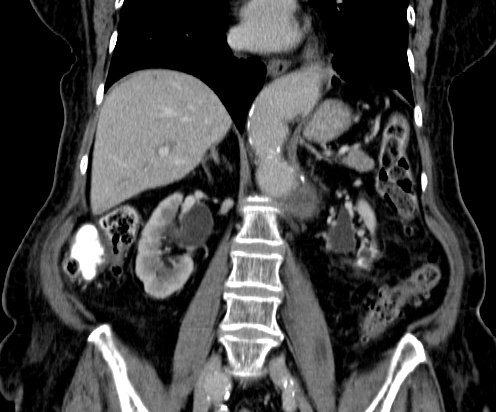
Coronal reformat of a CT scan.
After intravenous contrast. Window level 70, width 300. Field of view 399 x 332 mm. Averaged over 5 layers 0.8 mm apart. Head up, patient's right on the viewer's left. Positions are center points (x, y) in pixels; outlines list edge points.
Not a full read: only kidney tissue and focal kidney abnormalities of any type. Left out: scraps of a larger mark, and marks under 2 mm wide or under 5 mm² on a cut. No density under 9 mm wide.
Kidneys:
Right kidney tissue: outline (174, 192) (180, 192) (181, 202) (173, 220) (163, 237) (162, 259) (164, 265) (167, 267) (171, 264) (171, 260) (179, 254) (188, 253) (193, 259) (193, 270) (183, 287) (178, 292) (167, 299) (153, 298) (149, 296) (145, 290) (143, 282) (136, 274) (138, 245) (142, 233) (158, 205) (166, 197). Left kidney tissue: in two parts, outline (362, 199) (369, 203) (373, 209) (376, 219) (376, 228) (374, 232) (374, 235) (365, 229) (362, 224) (362, 221) (359, 219) (359, 216) (355, 210) (359, 200) and outline (373, 243) (375, 243) (374, 246) (377, 250) (376, 253) (377, 259) (371, 257) (371, 253) (367, 248) (366, 248) (360, 253) (360, 256) (364, 258) (363, 261) (369, 266) (367, 269) (362, 269) (360, 267) (357, 267) (356, 266) (356, 260) (357, 259) (357, 252) (359, 248) (364, 244) (372, 245).
Lesion of the left kidney, lower pole, 14 x 9 mm, at center (367, 256); average density 25 HU, hypodense to the adjacent parenchyma (85 HU).